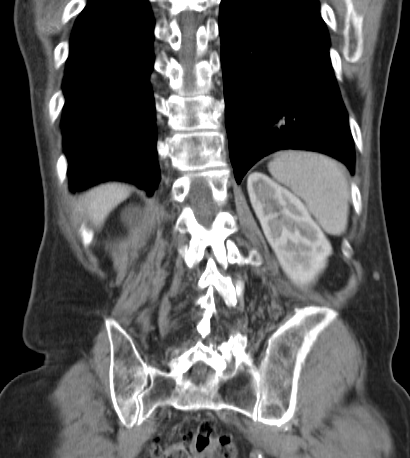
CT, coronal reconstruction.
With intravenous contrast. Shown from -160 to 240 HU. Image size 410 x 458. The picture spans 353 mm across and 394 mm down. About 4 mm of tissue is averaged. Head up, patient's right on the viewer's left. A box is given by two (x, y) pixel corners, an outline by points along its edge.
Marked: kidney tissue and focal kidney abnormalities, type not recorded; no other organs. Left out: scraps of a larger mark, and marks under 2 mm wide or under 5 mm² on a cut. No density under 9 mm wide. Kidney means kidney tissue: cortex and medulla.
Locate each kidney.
On the right, this cut meets only the lesion; it joins the kidney tissue on other slices. The left renal parenchyma is at (245, 169)-(333, 288).
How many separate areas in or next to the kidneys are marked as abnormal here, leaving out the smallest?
Two.
- Lesion of the right kidney, 24 by 22 mm, outline (128, 206) (140, 207) (144, 210) (147, 216) (145, 218) (145, 220) (141, 223) (143, 225) (142, 229) (137, 230) (134, 232) (136, 234) (131, 233) (132, 231) (130, 230) (128, 226) (121, 221) (120, 213) (125, 207); attenuation near 10 HU, near water density.
- Lesion of the left kidney, at (298, 230)-(307, 236); seen only at its margin on this cut.